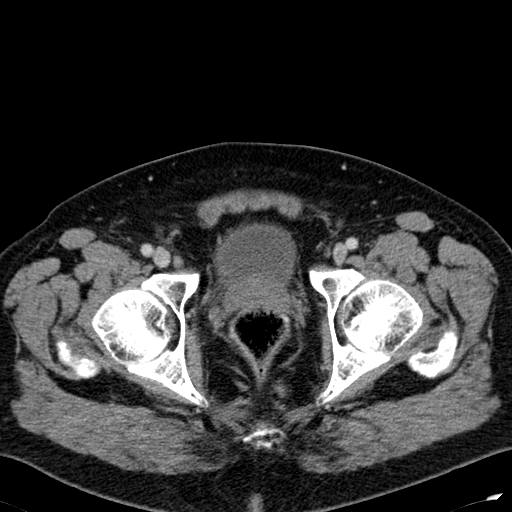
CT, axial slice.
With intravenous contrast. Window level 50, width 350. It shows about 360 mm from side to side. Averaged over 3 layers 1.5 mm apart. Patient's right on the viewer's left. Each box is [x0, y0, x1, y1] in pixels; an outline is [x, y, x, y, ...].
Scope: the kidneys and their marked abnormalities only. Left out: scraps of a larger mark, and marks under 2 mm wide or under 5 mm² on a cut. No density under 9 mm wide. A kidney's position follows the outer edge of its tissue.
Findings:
No kidney is on this slice, which lies about 19 cm below the level of the kidneys.